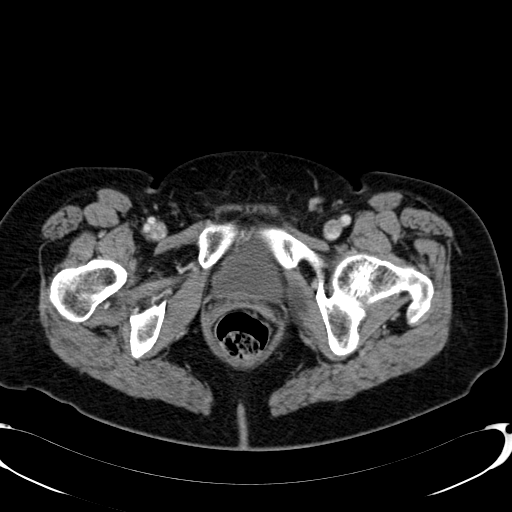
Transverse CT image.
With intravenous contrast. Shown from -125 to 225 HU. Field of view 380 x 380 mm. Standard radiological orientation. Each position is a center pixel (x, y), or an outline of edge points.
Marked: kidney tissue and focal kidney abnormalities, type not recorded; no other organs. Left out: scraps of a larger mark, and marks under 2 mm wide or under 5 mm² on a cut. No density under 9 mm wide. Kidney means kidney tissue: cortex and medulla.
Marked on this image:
No kidney is on this slice, which lies roughly 18 cm below the level of the kidneys.